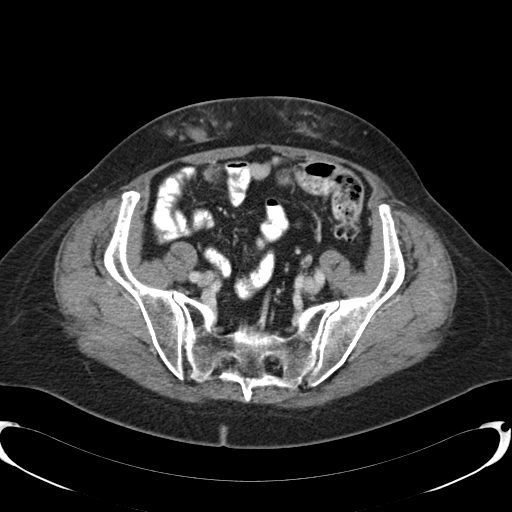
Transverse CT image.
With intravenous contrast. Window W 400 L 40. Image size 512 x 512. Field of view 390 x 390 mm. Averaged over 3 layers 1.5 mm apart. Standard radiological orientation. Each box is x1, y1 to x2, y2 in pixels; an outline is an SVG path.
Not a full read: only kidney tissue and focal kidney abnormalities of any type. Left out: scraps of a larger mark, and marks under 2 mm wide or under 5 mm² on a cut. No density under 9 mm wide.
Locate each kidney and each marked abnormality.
No kidney is on this slice, which lies about 9 cm below the level of the kidney.